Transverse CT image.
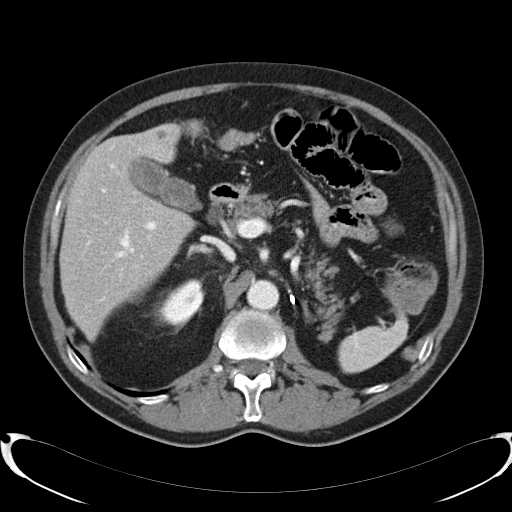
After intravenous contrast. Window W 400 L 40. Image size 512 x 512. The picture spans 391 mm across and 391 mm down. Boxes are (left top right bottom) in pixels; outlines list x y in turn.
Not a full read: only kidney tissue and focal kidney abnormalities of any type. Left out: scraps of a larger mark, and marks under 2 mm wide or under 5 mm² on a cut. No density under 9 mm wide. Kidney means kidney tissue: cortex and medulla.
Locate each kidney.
The right renal parenchyma is at (158 280 205 325); the slice crosses its upper pole. The left kidney is not seen on this cut.
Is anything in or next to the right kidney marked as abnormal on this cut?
No. No focal abnormality is marked in the right kidney on this image.
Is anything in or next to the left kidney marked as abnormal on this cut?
No.